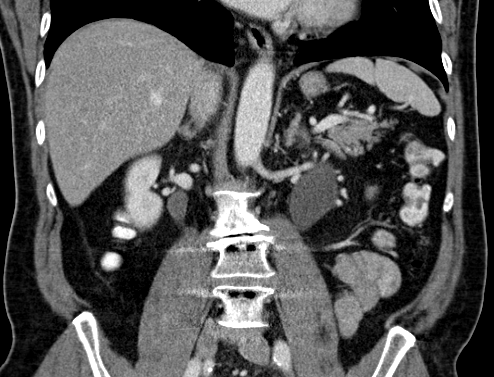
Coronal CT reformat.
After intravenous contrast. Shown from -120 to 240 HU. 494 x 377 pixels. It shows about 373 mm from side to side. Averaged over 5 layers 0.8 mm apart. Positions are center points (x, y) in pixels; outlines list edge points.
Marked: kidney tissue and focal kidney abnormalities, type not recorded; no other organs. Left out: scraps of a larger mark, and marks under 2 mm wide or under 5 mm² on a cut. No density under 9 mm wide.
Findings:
Right kidney tissue: outline (154, 156) (160, 159) (161, 166) (158, 177) (150, 190) (160, 197) (163, 206) (157, 220) (150, 227) (139, 228) (134, 224) (133, 220) (126, 210) (126, 189) (124, 186) (124, 181) (131, 166) (134, 163) (143, 158). The left kidney is not seen on this cut.
No focal abnormality is recorded in the right kidney on this cut.